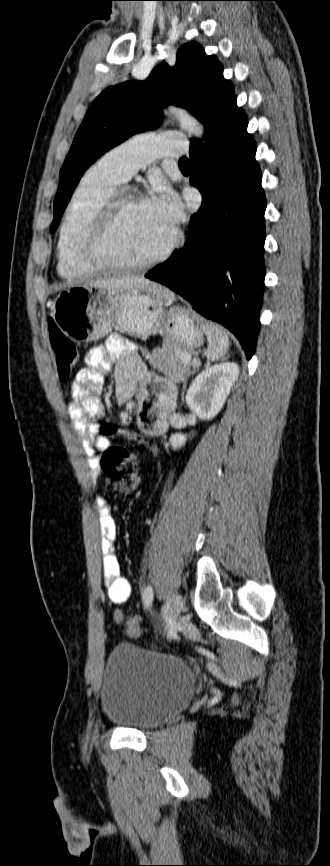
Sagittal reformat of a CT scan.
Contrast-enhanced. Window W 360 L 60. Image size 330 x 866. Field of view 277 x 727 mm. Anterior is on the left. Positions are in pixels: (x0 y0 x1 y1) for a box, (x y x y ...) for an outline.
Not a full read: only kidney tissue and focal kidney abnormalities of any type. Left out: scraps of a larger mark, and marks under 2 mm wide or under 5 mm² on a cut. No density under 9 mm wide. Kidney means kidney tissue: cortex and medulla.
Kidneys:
Left kidney tissue: in two parts, outline (176 432 181 432 185 436 185 443 181 447 175 449 170 443 170 440) and outline (220 362 234 362 238 366 238 377 232 385 230 395 228 396 223 408 218 415 213 420 199 420 188 409 186 400 188 389 199 373 202 373 204 370 211 366 215 366).
The left kidney shows no marked lesion here.